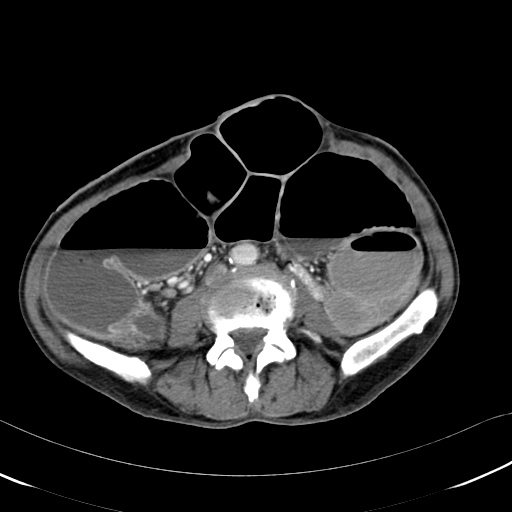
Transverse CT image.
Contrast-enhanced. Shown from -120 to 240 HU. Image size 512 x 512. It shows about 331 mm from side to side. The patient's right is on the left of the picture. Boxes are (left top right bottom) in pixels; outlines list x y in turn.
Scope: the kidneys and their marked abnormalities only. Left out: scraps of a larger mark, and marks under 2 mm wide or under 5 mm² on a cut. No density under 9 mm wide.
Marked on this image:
No kidney is on this slice, which lies roughly 5 cm below the level of the kidneys.